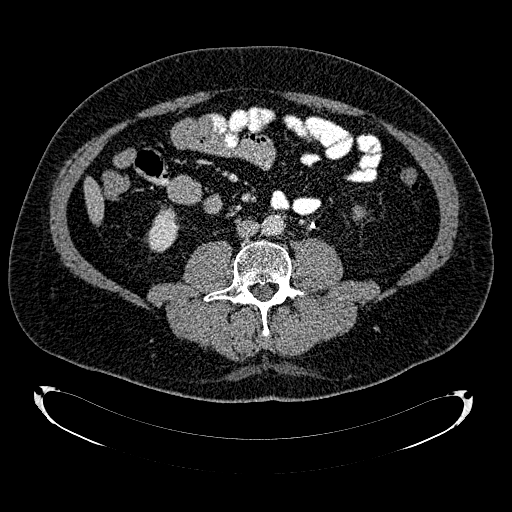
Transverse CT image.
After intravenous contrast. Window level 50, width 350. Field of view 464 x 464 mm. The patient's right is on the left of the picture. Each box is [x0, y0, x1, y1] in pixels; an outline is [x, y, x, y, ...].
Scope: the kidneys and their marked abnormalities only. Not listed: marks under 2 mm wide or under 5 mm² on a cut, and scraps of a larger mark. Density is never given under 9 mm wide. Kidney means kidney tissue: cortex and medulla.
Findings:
Right kidney tissue: outline [164, 208, 171, 209, 175, 212, 174, 218, 176, 223, 179, 225, 179, 228, 177, 231, 176, 240, 170, 248, 164, 252, 155, 252, 150, 247, 149, 243, 150, 230, 152, 228, 153, 221, 161, 210], at the level of its lower third. The left renal parenchyma is at [351, 204, 366, 219].
No focal lesion is recorded in either kidney on this cut.